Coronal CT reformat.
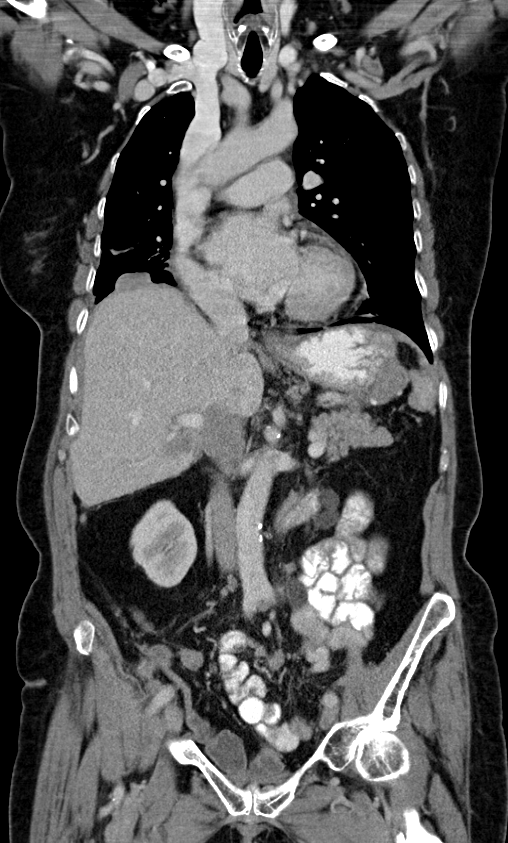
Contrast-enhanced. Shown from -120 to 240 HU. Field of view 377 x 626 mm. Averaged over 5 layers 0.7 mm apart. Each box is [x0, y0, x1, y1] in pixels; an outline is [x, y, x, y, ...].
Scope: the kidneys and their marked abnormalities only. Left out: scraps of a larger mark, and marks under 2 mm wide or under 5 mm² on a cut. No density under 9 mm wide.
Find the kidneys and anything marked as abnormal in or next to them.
Right kidney tissue: [131, 499, 199, 590]. The left kidney is not seen on this cut.
The right kidney shows no marked lesion here.